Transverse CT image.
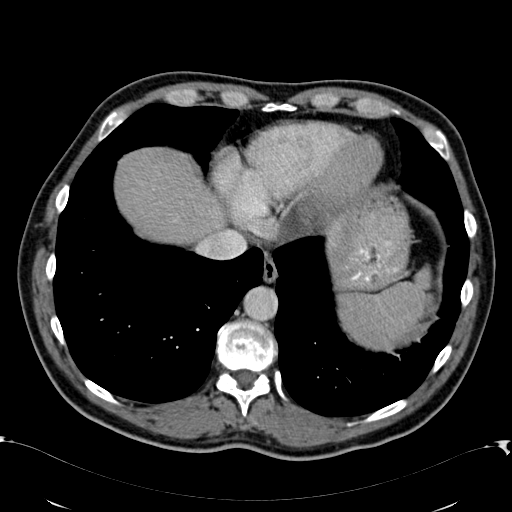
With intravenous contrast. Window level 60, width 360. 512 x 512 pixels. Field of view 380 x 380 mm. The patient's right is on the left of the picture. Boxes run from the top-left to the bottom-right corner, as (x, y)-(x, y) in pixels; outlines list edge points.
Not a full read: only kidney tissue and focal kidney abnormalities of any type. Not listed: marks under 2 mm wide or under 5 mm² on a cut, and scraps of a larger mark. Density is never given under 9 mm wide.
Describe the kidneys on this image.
No kidney is on this slice, which lies about 3 cm above the level of the kidneys.